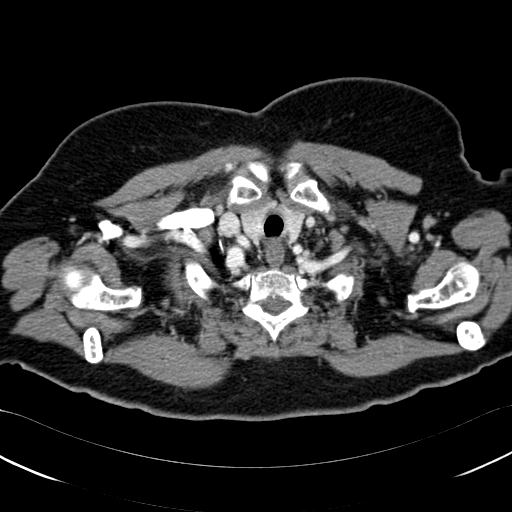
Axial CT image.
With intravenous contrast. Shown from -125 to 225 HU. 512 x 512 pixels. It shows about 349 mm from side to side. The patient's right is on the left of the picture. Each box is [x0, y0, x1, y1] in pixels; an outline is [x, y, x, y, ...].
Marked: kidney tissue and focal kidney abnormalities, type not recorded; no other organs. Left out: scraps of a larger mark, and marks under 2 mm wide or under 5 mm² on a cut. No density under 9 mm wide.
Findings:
The slice lies above the level of the kidneys, by about 21 cm; no kidney tissue is cut.